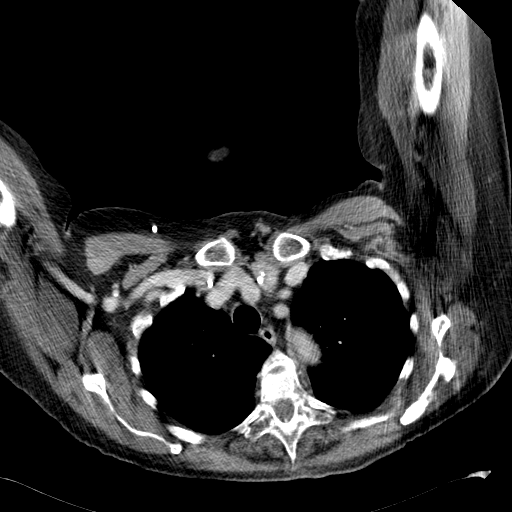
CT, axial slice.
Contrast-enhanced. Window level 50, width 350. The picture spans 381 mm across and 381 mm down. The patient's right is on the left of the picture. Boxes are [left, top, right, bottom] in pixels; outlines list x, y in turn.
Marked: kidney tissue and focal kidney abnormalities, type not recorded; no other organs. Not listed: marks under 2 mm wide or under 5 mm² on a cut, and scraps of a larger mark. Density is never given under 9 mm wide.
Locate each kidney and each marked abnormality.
This slice is about 17 cm above the level of the kidneys and shows no kidney.